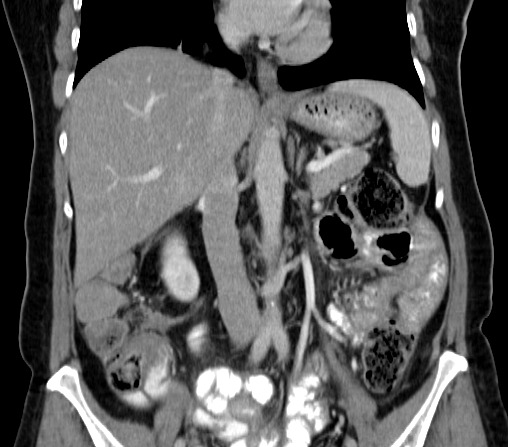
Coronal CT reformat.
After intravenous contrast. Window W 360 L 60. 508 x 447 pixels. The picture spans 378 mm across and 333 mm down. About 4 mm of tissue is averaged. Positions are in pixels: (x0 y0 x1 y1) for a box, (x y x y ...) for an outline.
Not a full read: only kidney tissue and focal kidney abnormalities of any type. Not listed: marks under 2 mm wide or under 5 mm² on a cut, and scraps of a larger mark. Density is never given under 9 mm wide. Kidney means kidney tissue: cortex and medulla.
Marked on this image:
Right kidney tissue: outline (175 236 179 236 183 240 187 254 195 266 199 278 198 293 195 299 191 302 182 302 175 298 169 292 167 284 163 278 164 250 168 240). The left kidney is not seen on this cut.
The right kidney shows no marked focal lesion here.